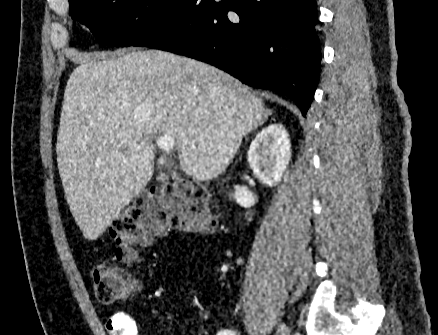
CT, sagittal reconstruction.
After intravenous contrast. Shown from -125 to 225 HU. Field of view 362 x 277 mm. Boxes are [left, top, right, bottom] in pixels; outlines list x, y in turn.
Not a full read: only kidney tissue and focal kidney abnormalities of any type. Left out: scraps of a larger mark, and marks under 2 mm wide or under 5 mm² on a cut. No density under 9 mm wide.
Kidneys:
Right kidney [246, 122, 292, 186].
No focal abnormality is recorded in the right kidney on this cut.